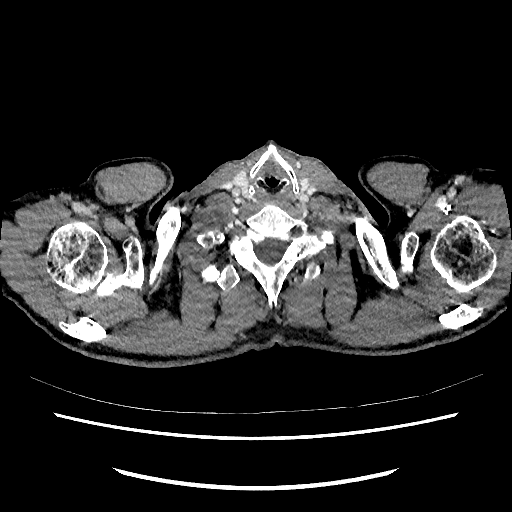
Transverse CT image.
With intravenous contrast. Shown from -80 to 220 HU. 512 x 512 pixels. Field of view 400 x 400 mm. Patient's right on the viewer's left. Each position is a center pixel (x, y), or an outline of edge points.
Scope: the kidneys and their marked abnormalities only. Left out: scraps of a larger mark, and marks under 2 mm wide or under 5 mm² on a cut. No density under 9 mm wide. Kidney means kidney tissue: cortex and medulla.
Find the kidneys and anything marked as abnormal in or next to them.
This slice is roughly 28 cm above the level of the kidneys and shows no kidney.